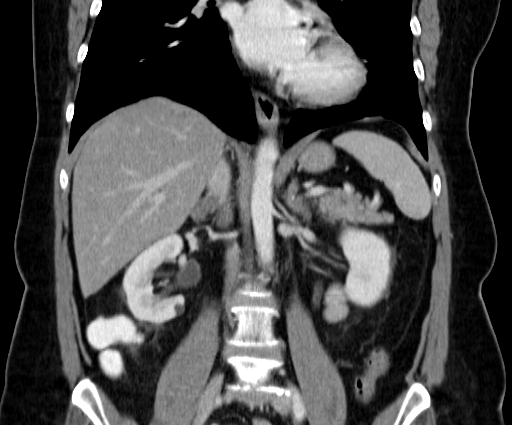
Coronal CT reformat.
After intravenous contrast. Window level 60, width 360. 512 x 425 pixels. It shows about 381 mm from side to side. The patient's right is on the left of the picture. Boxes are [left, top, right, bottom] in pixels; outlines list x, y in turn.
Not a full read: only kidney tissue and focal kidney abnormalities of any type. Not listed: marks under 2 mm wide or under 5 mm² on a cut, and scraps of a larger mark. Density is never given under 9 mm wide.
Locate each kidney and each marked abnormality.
Right kidney tissue: outline [172, 234, 177, 234, 180, 236, 181, 247, 175, 258, 171, 260, 166, 260, 156, 269, 153, 274, 152, 291, 155, 297, 153, 303, 156, 304, 158, 301, 168, 296, 177, 295, 181, 295, 183, 297, 185, 304, 184, 306, 179, 303, 175, 306, 174, 309, 176, 316, 169, 321, 162, 325, 151, 325, 136, 318, 133, 311, 129, 308, 128, 298, 124, 290, 123, 280, 130, 266, 142, 252, 165, 236, 169, 236]. Left kidney tissue: [339, 228, 391, 309].
[{"finding": "abnormality", "kidney": "right", "site": "medial part", "size": "9 x 8 mm", "location": "[173, 302, 186, 317]"}]
The left kidney shows no marked abnormality here.